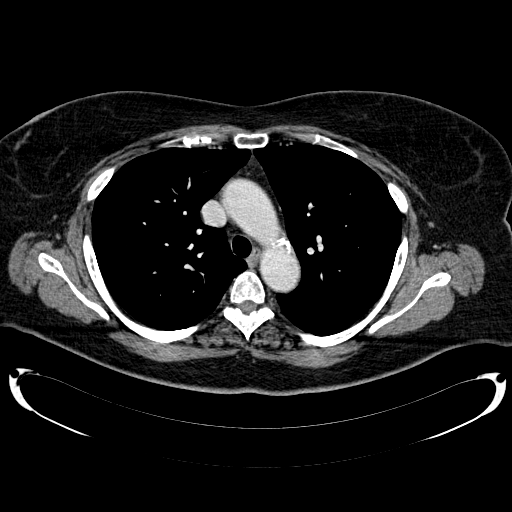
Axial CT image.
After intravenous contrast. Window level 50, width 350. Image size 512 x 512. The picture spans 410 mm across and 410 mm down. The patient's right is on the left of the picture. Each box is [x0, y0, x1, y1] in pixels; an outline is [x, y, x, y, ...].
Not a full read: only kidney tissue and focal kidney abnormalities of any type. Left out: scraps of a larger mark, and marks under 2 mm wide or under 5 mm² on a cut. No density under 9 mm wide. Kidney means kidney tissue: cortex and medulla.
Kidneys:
The slice lies above the level of the kidney, by roughly 24 cm; no kidney tissue is cut.